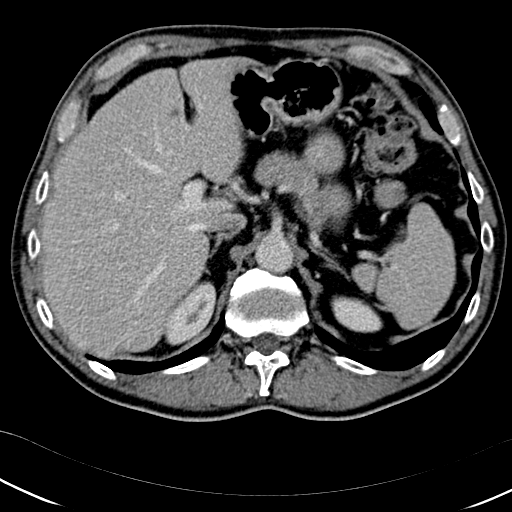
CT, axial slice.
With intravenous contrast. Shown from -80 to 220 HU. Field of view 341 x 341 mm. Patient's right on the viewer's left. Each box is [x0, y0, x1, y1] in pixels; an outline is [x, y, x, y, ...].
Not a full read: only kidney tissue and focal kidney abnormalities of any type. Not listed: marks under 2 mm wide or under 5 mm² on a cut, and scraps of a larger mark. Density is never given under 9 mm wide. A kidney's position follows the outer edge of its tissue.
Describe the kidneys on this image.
Right kidney tissue: [165, 282, 217, 346]; the slice crosses its upper pole. Left kidney [331, 297, 383, 334]; the slice crosses its upper pole.
No focal lesion is recorded in either kidney on this cut.